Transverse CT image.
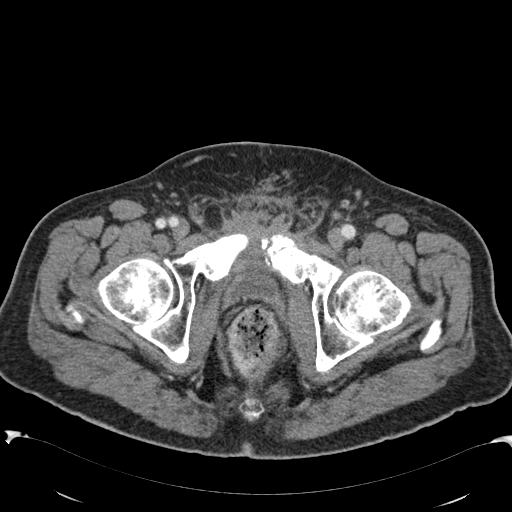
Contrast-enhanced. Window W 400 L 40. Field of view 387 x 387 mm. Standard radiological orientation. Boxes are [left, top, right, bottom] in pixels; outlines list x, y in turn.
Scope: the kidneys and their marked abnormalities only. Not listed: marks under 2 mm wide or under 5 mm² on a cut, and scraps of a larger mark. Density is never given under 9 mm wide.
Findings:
This slice is about 19 cm below the level of the kidneys and shows no kidney.